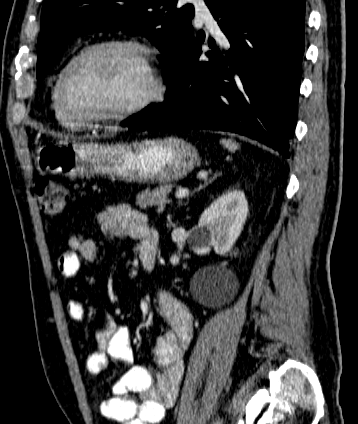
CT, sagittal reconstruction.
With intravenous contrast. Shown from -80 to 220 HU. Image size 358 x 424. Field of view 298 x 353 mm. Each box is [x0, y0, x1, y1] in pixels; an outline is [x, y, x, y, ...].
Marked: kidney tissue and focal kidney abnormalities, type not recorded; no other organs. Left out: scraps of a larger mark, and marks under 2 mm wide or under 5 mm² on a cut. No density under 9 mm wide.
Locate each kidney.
Left kidney tissue: outline [232, 191, 243, 191, 245, 193, 247, 203, 249, 206, 247, 215, 244, 225, 238, 235, 238, 238, 231, 246, 229, 251, 226, 254, 216, 254, 214, 247, 207, 247, 212, 238, 212, 234, 205, 226, 200, 226, 199, 220, 205, 209, 210, 205, 213, 200].
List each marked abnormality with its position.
- 22 mm focal abnormality of the left kidney, anterior part, at [187, 224, 213, 248]; mean about 10 HU, near water density, darker than the nearby kidney tissue (about 95 HU).
- The left kidney has a focal abnormality of 42 mm, outline [212, 263, 219, 263, 221, 265, 233, 269, 233, 273, 240, 282, 238, 290, 239, 293, 236, 295, 234, 299, 227, 305, 220, 306, 217, 308, 209, 308, 204, 305, 201, 305, 194, 299, 190, 293, 190, 281, 195, 271, 204, 265, 210, 265]; separate from the kidney tissue on this cut, joined to it elsewhere; about 5 HU inside, near water density.